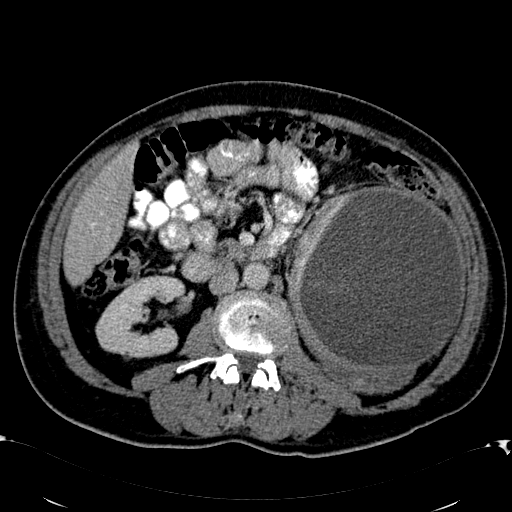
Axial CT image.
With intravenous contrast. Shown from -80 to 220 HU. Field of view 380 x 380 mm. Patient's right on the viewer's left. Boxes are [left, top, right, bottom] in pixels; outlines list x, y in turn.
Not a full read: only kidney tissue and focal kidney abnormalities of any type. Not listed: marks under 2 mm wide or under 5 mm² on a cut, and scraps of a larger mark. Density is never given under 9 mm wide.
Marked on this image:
Right kidney tissue: [93, 274, 185, 358]; the slice crosses its mid portion. Left kidney tissue: in two parts, outline [364, 186, 367, 187, 353, 193, 338, 208, 336, 214, 330, 220, 321, 237, 312, 250, 305, 264, 300, 279, 300, 300, 302, 308, 319, 340, 336, 356, 354, 365, 372, 370, 393, 370, 415, 367, 397, 390, 389, 392, 362, 392, 347, 384, 333, 374, 322, 363, 303, 338, 292, 318, 290, 311, 289, 276, 302, 237, 310, 228, 317, 213, 324, 204, 339, 194, 345, 194, 348, 190, 353, 190, 355, 188] and [372, 184, 412, 194].
138 mm lesion of the left kidney, outline [365, 188, 389, 189, 402, 192, 410, 192, 423, 196, 453, 224, 460, 237, 461, 248, 467, 266, 464, 300, 462, 303, 457, 324, 452, 337, 449, 339, 443, 349, 417, 367, 394, 370, 371, 370, 353, 365, 335, 356, 319, 341, 302, 309, 300, 301, 300, 278, 305, 263, 312, 249, 321, 236, 330, 219, 336, 213, 338, 207, 352, 193]; about 15 HU inside, near water density, darker than the nearby kidney tissue (about 60 HU).